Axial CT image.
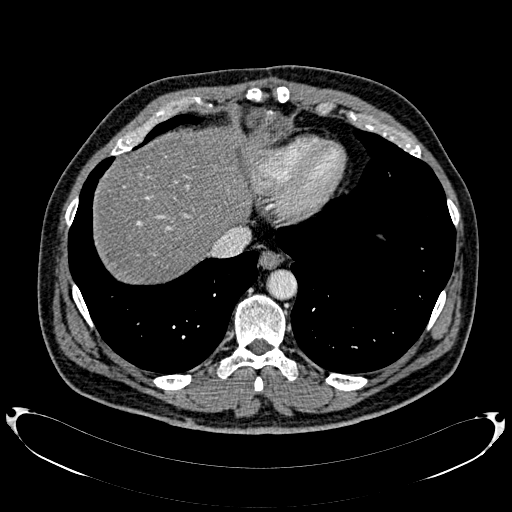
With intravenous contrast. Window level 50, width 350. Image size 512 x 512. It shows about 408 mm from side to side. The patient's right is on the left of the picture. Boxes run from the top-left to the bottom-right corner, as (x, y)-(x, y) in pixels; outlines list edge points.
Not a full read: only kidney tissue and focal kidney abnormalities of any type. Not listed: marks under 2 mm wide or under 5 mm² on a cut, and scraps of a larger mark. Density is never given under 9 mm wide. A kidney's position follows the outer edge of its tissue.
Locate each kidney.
No kidney is on this slice, which lies roughly 9 cm above the level of the kidneys.
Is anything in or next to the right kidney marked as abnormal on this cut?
No.
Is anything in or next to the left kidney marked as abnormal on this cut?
No.